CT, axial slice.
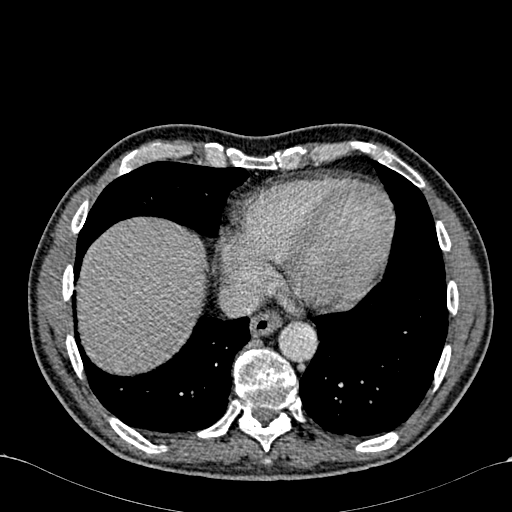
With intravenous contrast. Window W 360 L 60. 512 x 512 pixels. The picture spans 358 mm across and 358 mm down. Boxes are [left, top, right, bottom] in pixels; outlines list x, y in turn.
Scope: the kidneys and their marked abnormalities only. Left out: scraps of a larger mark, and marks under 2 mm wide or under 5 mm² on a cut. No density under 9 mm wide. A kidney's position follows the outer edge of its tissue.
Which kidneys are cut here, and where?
The slice lies above the level of the kidney, by about 7 cm; no kidney tissue is cut.
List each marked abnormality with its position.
None.